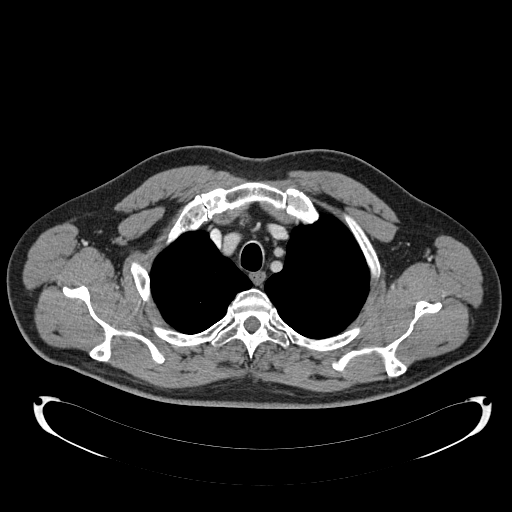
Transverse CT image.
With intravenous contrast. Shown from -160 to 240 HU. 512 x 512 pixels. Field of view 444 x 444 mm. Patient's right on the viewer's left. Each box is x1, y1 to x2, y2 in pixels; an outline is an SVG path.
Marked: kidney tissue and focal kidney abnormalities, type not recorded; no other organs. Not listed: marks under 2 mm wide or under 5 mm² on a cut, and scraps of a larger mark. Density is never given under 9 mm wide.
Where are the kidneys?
The slice lies above the level of the kidneys, by roughly 26 cm; no kidney tissue is cut.
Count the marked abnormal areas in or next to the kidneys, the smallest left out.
None.